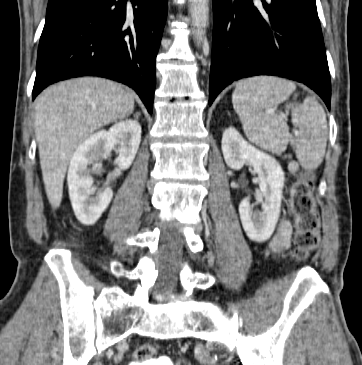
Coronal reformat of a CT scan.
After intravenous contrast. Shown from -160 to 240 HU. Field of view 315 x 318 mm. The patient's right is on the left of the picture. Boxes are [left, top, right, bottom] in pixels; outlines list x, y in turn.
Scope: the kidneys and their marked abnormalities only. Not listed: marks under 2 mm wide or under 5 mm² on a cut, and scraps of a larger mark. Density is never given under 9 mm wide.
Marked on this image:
The right renal parenchyma is at [65, 117, 144, 229]. Left kidney tissue: [219, 125, 287, 245].
No focal abnormality is marked in either kidney on this image.